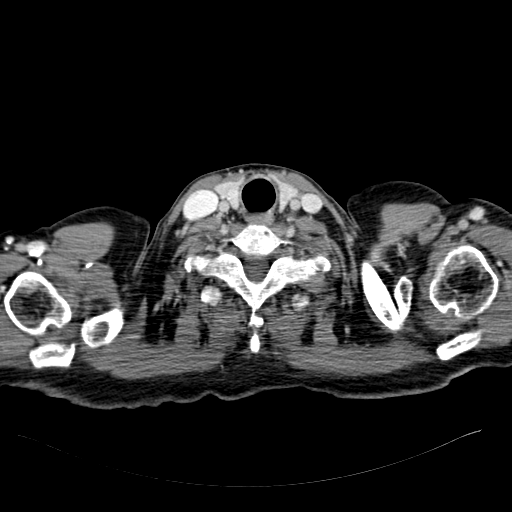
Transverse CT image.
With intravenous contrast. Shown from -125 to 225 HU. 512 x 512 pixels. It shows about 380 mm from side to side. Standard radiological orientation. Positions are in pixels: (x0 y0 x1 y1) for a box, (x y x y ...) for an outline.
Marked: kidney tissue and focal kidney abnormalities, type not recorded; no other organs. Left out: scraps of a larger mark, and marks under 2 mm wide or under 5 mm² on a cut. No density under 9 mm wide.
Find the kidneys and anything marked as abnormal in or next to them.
No kidney is on this slice, which lies roughly 28 cm above the level of the kidneys.